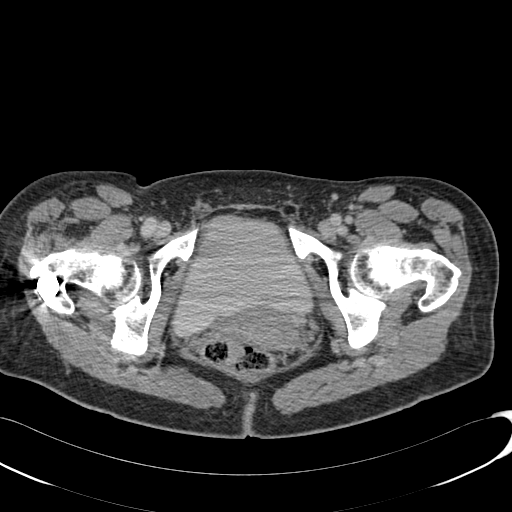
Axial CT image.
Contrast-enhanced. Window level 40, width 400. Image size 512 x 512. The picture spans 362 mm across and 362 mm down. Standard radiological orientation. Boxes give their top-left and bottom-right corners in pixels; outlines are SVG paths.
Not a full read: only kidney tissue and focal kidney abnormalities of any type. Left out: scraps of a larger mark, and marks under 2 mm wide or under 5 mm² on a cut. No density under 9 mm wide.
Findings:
This slice is about 21 cm below the level of the kidneys and shows no kidney.